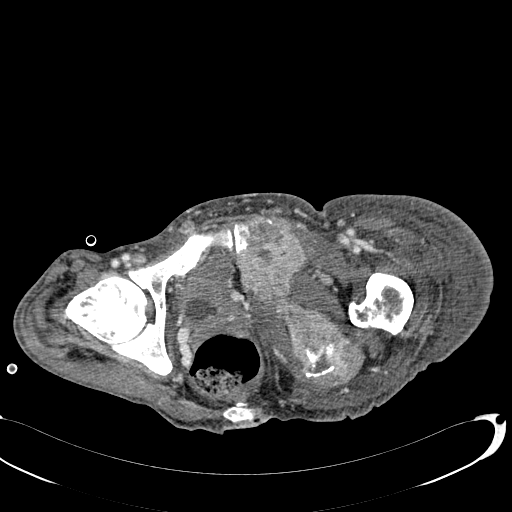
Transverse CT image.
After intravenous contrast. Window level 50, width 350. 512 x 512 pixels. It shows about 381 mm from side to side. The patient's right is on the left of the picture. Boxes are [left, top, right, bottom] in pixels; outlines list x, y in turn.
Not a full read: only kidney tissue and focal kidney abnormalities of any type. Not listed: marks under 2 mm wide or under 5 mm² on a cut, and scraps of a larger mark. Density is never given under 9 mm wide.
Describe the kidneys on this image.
No kidney is on this slice, which lies about 14 cm below the level of the kidney.